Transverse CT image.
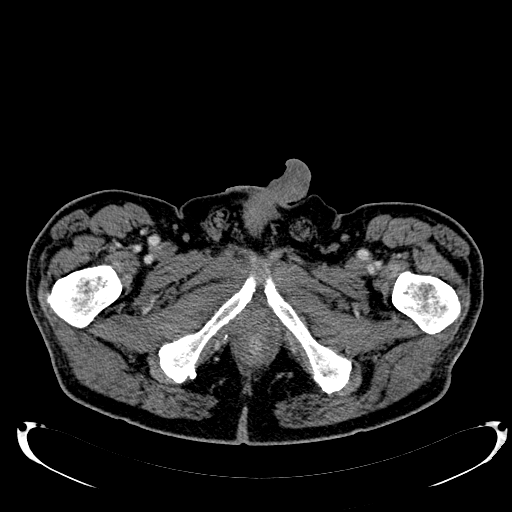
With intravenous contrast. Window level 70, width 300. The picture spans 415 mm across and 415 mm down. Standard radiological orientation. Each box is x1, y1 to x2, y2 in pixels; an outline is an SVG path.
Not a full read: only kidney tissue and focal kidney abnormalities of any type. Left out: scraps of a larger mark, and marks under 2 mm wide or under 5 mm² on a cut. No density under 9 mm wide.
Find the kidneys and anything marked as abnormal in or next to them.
The slice lies below the level of the kidneys, by roughly 21 cm; no kidney tissue is cut.